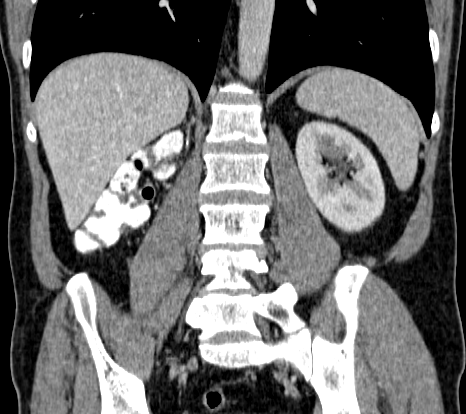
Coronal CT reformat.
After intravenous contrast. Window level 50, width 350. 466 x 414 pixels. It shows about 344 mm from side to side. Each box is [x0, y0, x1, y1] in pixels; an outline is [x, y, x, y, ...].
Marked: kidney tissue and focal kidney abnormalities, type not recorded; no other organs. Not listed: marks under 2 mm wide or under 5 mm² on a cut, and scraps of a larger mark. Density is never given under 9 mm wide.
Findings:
The right kidney is not seen on this cut. Left kidney tissue: [294, 120, 387, 234].